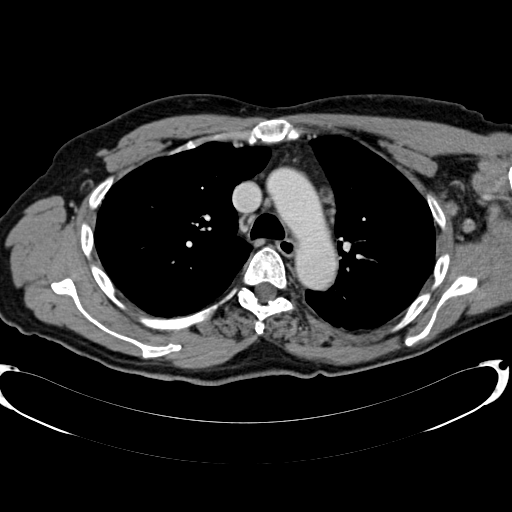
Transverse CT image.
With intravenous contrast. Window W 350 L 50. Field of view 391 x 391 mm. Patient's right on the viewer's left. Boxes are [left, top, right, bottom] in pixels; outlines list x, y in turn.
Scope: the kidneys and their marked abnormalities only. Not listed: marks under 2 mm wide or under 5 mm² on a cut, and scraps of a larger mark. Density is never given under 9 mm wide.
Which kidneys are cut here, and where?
No kidney is on this slice, which lies about 21 cm above the level of the kidneys.
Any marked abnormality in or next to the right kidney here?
No.
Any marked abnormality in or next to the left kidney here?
No.